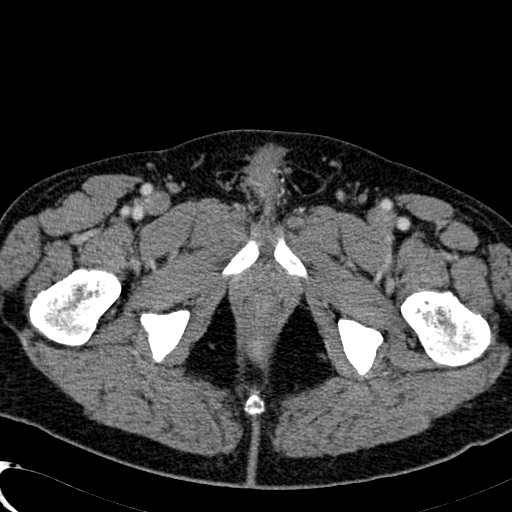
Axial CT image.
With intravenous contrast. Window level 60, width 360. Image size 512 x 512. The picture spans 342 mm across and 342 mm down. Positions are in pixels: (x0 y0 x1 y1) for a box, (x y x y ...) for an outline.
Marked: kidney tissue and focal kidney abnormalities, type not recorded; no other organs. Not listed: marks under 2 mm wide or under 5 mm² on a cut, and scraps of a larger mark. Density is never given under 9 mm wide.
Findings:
The slice lies below the level of the kidneys, by roughly 19 cm; no kidney tissue is cut.